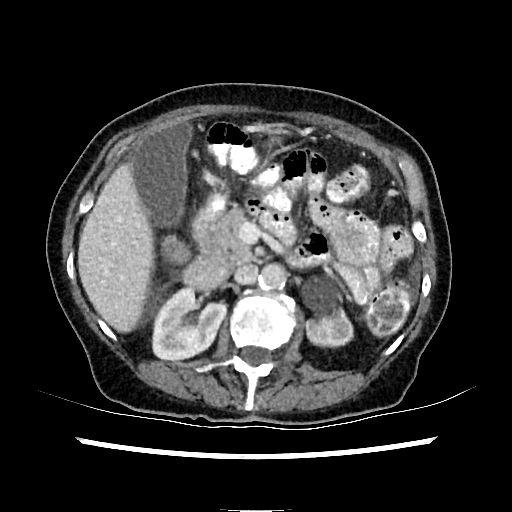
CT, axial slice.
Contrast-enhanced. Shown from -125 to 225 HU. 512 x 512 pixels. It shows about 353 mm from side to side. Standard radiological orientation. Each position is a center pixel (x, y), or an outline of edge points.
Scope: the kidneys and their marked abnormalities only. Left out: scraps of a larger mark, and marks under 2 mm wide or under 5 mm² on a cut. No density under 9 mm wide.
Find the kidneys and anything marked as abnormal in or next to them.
Right kidney tissue: outline (188, 288) (193, 290) (195, 295) (192, 306) (188, 310) (188, 313) (182, 317) (182, 323) (186, 327) (193, 327) (197, 323) (198, 315) (208, 305) (224, 305) (226, 309) (226, 317) (222, 320) (221, 326) (217, 334) (215, 334) (214, 340) (208, 347) (200, 350) (189, 359) (165, 360) (164, 358) (159, 357) (153, 351) (154, 331) (157, 325) (157, 320) (164, 306) (183, 289). Left kidney tissue: outline (340, 307) (345, 309) (345, 313) (352, 325) (353, 333) (349, 340) (344, 343) (344, 345) (329, 346) (319, 345) (310, 341) (307, 334) (307, 323) (309, 321) (313, 324) (316, 324) (323, 317) (326, 319) (330, 316) (333, 316) (336, 313) (337, 309); the slice crosses its interpolar region.
No focal lesion is recorded in either kidney on this cut.